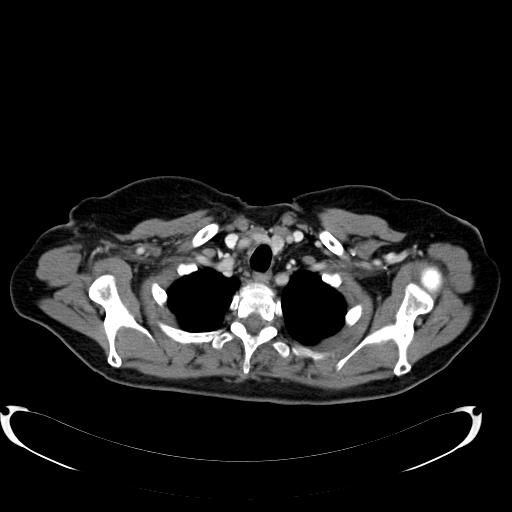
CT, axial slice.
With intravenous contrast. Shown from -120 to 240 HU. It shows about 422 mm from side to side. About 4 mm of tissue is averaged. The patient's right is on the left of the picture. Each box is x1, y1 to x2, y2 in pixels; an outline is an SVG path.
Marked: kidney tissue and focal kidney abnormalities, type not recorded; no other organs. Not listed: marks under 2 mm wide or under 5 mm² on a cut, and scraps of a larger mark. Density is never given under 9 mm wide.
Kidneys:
No kidney is on this slice, which lies roughly 21 cm above the level of the kidneys.